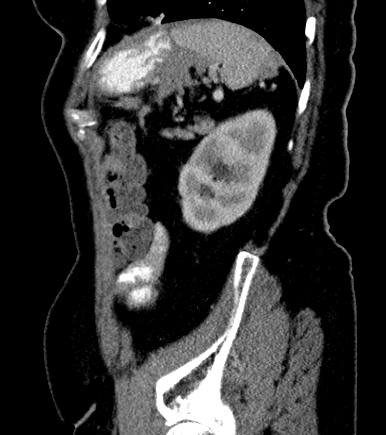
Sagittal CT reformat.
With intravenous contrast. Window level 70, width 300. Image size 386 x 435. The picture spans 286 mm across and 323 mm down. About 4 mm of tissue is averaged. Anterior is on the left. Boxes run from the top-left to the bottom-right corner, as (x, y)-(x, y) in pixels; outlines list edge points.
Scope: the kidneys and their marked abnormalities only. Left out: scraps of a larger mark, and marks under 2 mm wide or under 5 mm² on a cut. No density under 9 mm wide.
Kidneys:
Left kidney tissue: (177, 108)-(279, 236).
No focal abnormality is marked in the left kidney on this image.